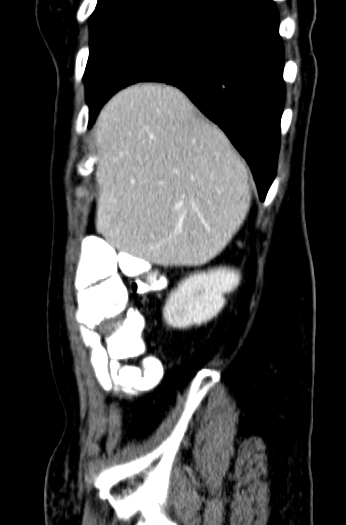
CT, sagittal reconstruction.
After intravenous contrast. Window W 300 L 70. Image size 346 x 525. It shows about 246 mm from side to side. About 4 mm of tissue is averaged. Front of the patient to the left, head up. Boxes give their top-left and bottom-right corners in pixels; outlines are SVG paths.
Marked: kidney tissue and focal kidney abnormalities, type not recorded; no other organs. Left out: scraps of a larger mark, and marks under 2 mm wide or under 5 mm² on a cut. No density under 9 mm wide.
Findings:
Right kidney tissue: outline M218 268L234 270L238 274L240 282L236 287L227 292L224 297L225 299L221 305V308L217 313L205 322L195 323L186 327H177L170 324L165 318V306L168 299L182 282L195 274H200Z.
No focal lesion is recorded in the right kidney on this cut.